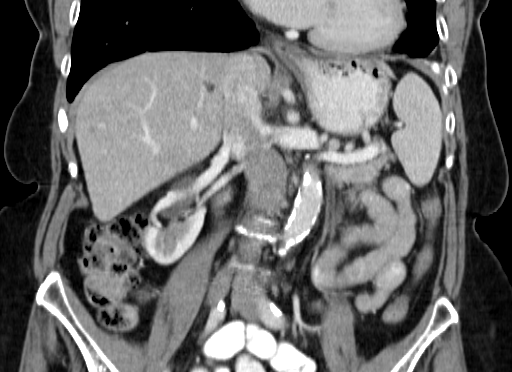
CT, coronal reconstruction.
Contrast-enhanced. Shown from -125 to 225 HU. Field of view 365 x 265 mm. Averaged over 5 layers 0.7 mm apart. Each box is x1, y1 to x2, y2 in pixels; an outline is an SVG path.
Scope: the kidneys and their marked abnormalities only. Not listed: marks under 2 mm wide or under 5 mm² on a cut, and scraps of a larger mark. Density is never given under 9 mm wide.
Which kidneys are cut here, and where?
Right kidney x1=142 y1=204 x2=207 y2=267. The left kidney is not seen on this cut.
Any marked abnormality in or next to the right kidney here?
None to list on this cut.
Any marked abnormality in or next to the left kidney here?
No.